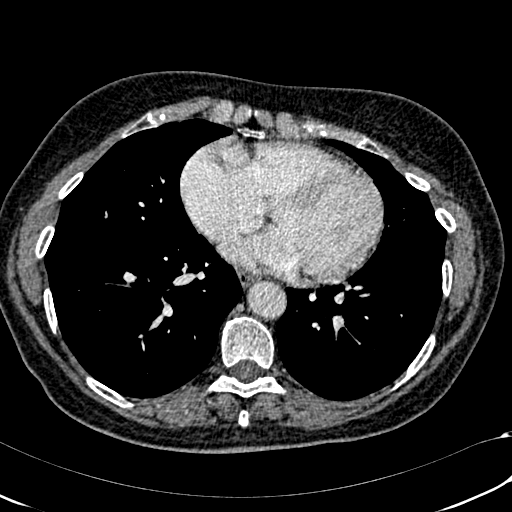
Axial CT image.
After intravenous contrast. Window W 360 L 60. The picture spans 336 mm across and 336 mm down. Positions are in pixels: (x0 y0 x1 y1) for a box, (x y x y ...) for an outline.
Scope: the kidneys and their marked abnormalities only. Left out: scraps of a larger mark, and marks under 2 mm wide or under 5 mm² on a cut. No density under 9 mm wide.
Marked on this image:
The slice lies above the level of the kidneys, by roughly 9 cm; no kidney tissue is cut.